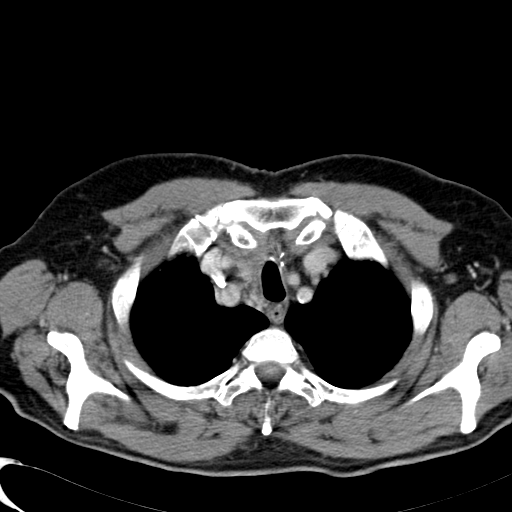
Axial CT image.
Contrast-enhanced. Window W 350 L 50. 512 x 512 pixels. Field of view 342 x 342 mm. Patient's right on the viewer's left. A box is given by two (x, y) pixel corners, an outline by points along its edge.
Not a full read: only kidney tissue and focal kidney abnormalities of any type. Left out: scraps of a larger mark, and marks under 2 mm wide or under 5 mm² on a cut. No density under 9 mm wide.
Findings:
No kidney is on this slice, which lies roughly 24 cm above the level of the kidneys.